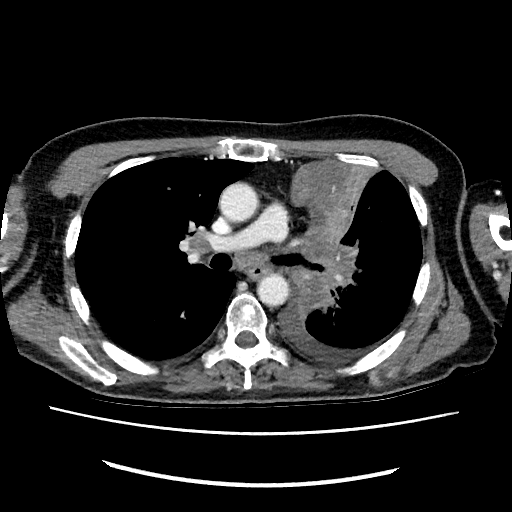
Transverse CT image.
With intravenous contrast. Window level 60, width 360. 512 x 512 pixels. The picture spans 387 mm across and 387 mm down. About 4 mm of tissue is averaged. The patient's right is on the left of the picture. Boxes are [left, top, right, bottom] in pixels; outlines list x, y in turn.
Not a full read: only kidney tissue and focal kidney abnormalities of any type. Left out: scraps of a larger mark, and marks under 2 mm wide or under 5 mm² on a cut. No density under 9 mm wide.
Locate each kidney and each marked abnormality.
The slice lies above the level of the kidney, by about 17 cm; no kidney tissue is cut.